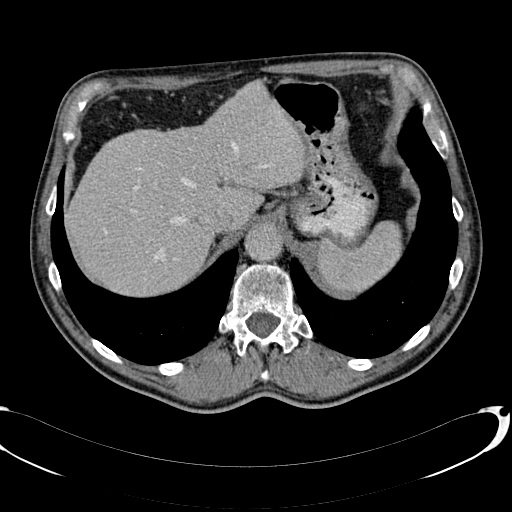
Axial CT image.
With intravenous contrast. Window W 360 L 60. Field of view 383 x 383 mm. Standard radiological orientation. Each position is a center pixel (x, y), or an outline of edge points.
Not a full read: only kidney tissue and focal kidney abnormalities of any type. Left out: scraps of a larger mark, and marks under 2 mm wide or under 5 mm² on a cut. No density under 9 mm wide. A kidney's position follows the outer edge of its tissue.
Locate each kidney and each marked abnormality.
This slice is about 3 cm above the level of the kidneys and shows no kidney.